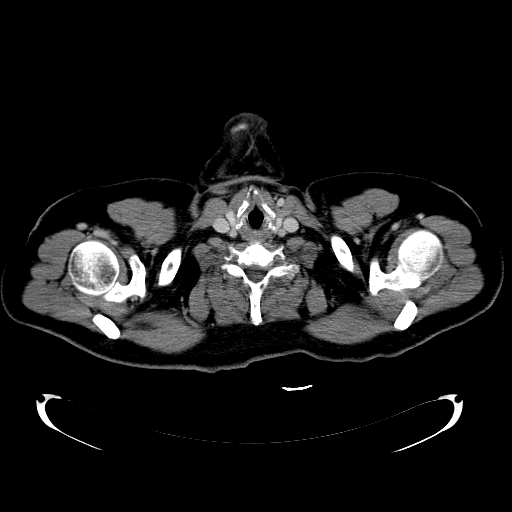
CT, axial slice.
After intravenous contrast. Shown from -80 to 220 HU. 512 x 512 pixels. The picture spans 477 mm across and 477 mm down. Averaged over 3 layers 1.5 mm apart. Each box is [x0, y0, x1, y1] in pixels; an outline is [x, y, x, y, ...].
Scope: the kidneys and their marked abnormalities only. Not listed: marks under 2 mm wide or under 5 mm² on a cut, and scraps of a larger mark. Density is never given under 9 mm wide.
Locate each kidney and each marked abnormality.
This slice is roughly 27 cm above the level of the kidneys and shows no kidney.